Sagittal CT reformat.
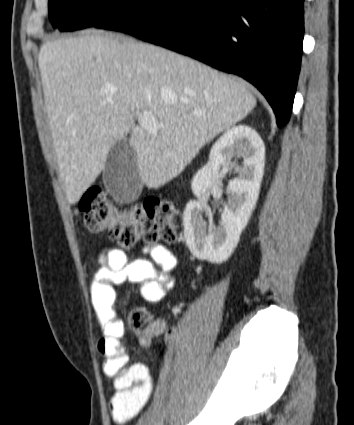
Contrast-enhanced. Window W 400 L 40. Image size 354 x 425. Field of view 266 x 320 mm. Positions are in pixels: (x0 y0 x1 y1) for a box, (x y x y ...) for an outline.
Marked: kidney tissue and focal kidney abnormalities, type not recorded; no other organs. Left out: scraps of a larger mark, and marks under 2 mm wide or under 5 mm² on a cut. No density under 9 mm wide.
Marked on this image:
Right kidney tissue: (181 124 267 265).
The right kidney shows no marked lesion here.